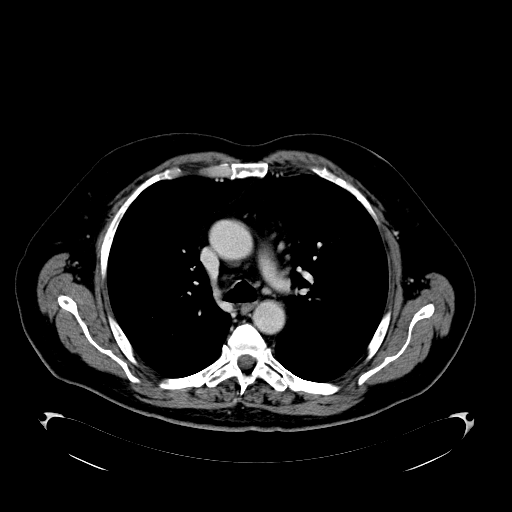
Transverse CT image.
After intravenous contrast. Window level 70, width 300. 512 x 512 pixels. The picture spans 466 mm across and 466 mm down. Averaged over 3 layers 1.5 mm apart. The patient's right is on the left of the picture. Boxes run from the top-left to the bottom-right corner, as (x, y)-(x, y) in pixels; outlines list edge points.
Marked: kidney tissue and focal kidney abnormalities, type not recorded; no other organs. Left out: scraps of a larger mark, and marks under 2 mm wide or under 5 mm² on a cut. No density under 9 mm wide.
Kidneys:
The slice lies above the level of the kidneys, by roughly 21 cm; no kidney tissue is cut.